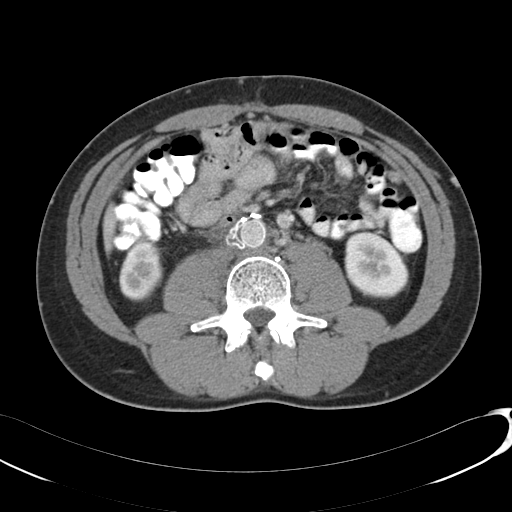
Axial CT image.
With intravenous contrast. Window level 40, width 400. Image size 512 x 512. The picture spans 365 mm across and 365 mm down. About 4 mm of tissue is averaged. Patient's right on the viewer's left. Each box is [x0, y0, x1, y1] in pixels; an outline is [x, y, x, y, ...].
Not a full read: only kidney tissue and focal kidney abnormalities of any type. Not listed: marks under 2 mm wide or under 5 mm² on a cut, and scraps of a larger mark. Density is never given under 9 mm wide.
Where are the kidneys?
Right kidney tissue: outline [140, 244, 154, 245, 159, 250, 161, 279, 159, 285, 154, 289, 149, 296, 145, 297, 144, 299, 130, 299, 122, 292, 122, 289, 120, 288, 120, 273, 122, 271, 123, 264, 125, 263, 126, 257, 128, 256, 129, 252]; the slice crosses its lower pole. Left kidney tissue: outline [358, 233, 377, 234, 378, 236, 384, 238, 388, 243, 390, 243, 391, 246, 400, 254, 401, 259, 403, 260, 405, 267, 407, 268, 408, 278, 404, 288, 396, 295, 368, 295, 367, 293, 362, 292, 360, 289, 356, 288, 349, 279, 348, 273, 346, 272, 345, 264, 346, 243, 348, 242, 349, 237, 353, 234], at the level of its lower pole.
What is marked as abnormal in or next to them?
No focal lesion is recorded in either kidney on this cut.